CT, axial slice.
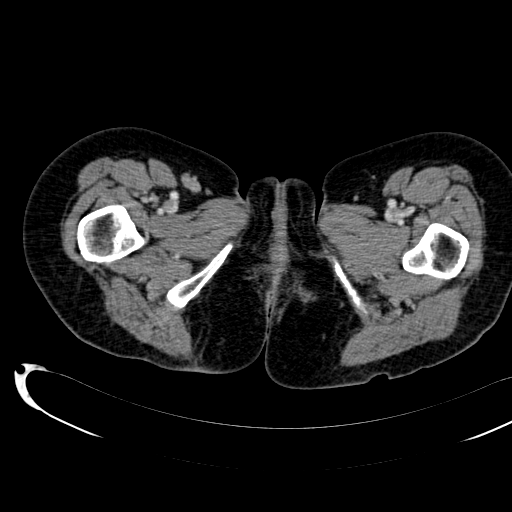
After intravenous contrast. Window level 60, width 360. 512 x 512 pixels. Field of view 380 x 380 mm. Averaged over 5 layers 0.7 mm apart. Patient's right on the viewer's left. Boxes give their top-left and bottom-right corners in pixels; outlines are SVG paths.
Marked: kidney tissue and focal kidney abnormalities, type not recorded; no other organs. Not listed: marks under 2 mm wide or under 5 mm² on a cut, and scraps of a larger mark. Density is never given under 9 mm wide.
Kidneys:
The slice lies below the level of the kidneys, by about 26 cm; no kidney tissue is cut.